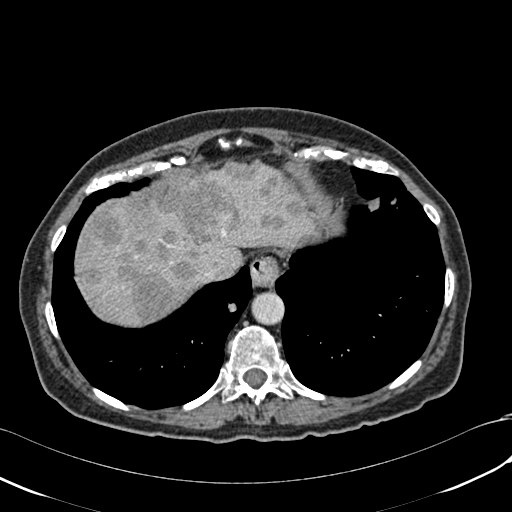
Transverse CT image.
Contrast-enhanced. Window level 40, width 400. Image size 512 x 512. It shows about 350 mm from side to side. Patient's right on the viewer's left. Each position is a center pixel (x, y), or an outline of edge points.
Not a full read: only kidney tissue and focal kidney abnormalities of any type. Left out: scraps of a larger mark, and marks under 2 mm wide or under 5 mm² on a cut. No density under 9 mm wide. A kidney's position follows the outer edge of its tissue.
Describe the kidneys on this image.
This slice is roughly 5 cm above the level of the kidneys and shows no kidney.